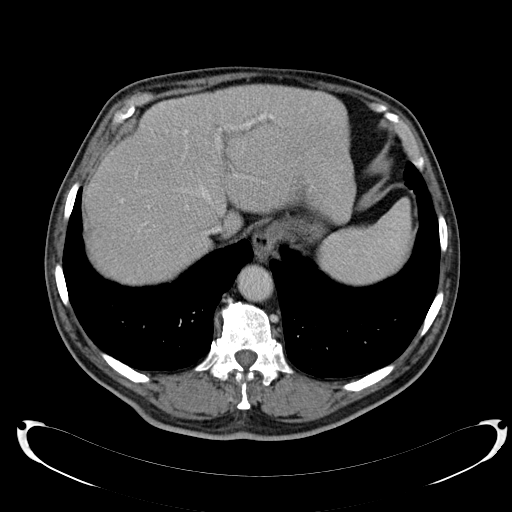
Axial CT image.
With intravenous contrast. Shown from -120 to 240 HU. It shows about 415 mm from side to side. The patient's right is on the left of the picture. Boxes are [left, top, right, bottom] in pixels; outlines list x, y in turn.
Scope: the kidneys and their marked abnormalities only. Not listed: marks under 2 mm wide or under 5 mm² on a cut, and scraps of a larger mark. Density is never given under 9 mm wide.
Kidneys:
This slice is about 6 cm above the level of the kidneys and shows no kidney.